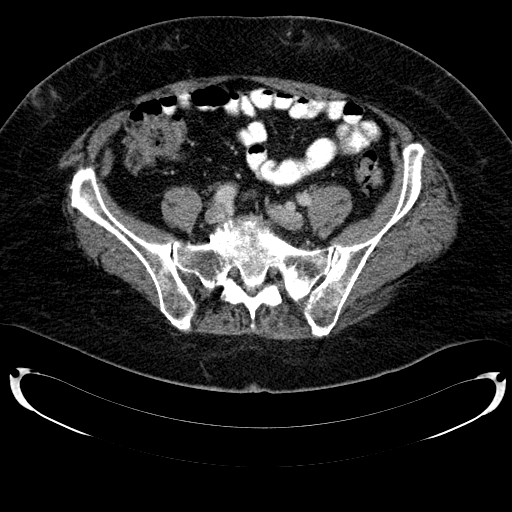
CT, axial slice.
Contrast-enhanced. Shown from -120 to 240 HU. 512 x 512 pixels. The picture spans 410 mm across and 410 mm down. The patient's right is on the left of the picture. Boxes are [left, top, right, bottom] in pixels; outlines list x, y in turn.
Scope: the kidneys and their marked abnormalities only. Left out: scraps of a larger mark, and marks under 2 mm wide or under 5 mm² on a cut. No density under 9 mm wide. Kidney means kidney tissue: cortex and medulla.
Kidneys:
No kidney is on this slice, which lies about 5 cm below the level of the kidney.